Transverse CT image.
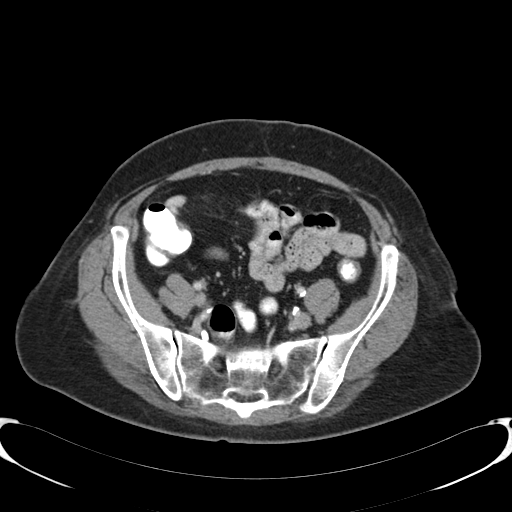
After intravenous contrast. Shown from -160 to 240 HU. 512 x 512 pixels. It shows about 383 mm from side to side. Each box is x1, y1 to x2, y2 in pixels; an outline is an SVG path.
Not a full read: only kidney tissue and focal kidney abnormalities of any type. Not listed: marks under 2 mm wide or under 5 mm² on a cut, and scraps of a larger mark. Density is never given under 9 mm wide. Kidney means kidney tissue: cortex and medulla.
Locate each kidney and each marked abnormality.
This slice is about 7 cm below the level of the kidneys and shows no kidney.